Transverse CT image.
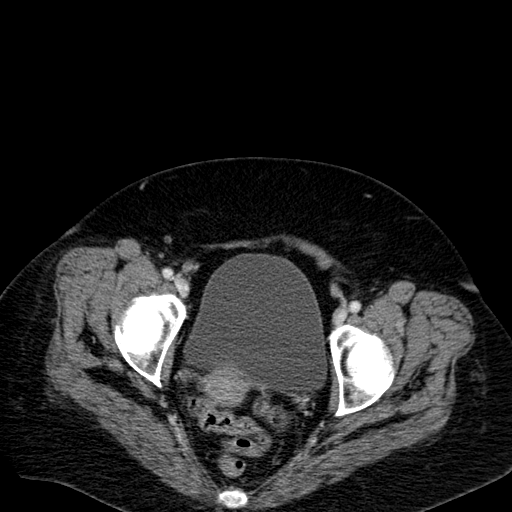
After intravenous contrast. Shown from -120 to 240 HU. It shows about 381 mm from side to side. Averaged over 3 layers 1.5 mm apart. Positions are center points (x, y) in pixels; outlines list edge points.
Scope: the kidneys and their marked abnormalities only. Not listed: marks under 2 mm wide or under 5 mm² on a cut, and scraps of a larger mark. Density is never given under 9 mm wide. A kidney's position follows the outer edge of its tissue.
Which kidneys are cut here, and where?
The slice lies below the level of the kidneys, by roughly 14 cm; no kidney tissue is cut.
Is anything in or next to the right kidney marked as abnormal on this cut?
No.
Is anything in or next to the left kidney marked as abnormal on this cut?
No.